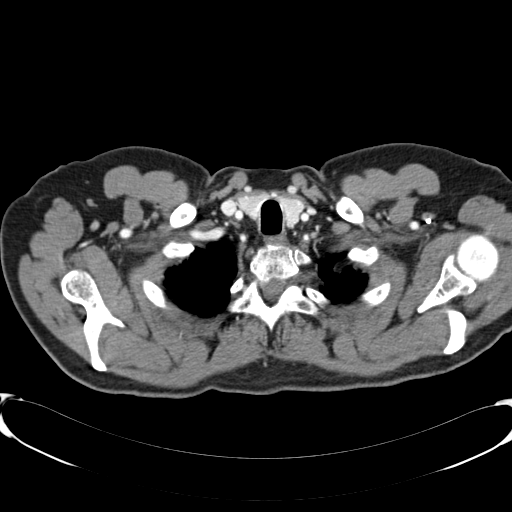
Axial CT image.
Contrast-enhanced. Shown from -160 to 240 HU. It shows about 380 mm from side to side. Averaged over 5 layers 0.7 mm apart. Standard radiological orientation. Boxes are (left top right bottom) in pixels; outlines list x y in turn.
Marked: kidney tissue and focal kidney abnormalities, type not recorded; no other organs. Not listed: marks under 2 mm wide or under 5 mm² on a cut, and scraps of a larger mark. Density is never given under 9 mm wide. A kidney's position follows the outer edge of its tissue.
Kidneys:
The slice lies above the level of the kidneys, by roughly 29 cm; no kidney tissue is cut.